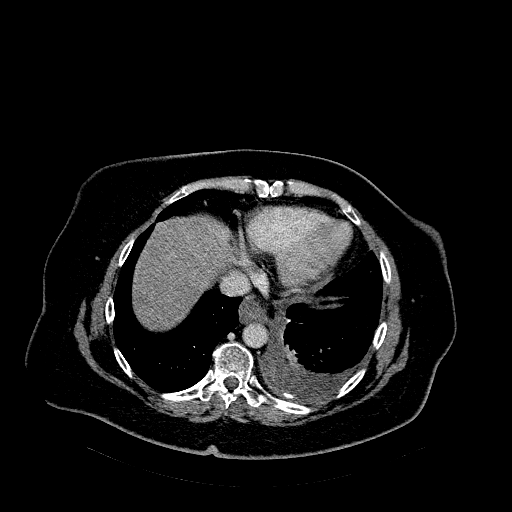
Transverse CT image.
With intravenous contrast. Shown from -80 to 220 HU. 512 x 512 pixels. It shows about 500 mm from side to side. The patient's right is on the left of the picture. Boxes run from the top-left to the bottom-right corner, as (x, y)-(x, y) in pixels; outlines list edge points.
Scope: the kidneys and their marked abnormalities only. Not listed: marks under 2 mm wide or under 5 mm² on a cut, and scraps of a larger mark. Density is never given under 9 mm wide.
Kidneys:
No kidney is on this slice, which lies roughly 8 cm above the level of the kidneys.